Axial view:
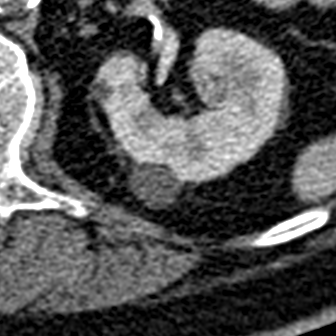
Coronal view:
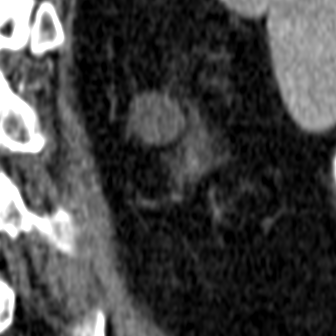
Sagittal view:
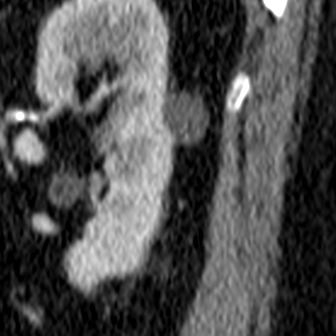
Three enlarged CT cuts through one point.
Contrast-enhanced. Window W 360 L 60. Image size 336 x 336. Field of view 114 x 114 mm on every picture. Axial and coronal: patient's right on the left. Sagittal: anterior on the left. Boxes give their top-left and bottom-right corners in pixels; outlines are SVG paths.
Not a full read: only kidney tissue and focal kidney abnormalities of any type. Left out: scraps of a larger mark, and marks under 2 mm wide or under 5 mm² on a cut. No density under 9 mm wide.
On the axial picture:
Left kidney tissue: outline M209 28H225L227 32L244 35L256 42L262 43V45L271 52H276L279 55L281 64L286 67V102L281 105L279 126L274 133L267 138L258 154L247 163L239 164L233 171H229L223 175L212 176L210 180H204L200 183H188L185 185L182 175L166 161L134 162L126 153V150L119 146L116 135L112 129V123L107 119V112L104 107L112 89L103 81H100V67L109 54L115 52H133L138 55L143 66L141 68V84L143 89L146 94L150 96L151 102L158 113L162 117H173L177 120H192L200 115H204L207 110L218 104V97L214 95L211 83L207 79L199 78L192 69L194 43L199 35L207 32Z.
Lesion of the left kidney, medial part, 0.8 x 0.6 cm, outline M93 81H104L109 86H111L112 92L109 95V98L107 100H95L90 97L87 90L88 86Z. Lesion of the left kidney, posteromedial part, 2.0 x 1.7 cm, outline M137 161H167L182 174L184 187L182 189V194L177 199V204L170 209H151L146 207L126 189V181L129 177V166Z; about 20 HU inside, hypodense to the adjacent parenchyma (125 HU).
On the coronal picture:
On the left, this cut meets only the lesion; it joins the kidney tissue on other slices.
2.0 x 1.9 cm lesion of the left kidney, outline M146 93L166 94L171 98L178 99L182 105L184 120L180 130L163 146H146L135 134L128 132L127 129L126 115L133 99Z.
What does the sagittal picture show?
Left kidney tissue: outline M71 0H154L156 2L168 31L167 60L169 79L167 90L171 94L170 98L164 101L161 112V122L165 130L181 143V146L173 149L171 174L164 192L159 224L155 236L147 247L142 264L128 275H120L105 280L91 289L79 287L69 277L67 255L85 235L95 207L102 200L107 191L108 181L105 157L101 150L100 138L109 109L113 104V101L108 96L106 86L107 83L115 77L116 69L112 64L106 63L94 71L84 72L79 80L75 102L73 105L64 108H50L43 105L38 97L36 89L37 53L40 43V32L43 25L51 17L53 11L59 9L66 1Z.
The left kidney has a lesion of 1.9 x 1.6 cm, posterior part, outline M175 94H199L204 100L209 116V123L203 140L194 147H186L171 137L165 131L161 123V111L164 100Z.
The lesion at x1=124 y1=159 x2=186 y2=211 (axial), x1=124 y1=91 x2=186 y2=149 (coronal) and x1=159 y1=92 x2=211 y2=149 (sagittal) is one and the same: left kidney, posteromedial part, at the junction of the middle third and upper third, 20 mm wide, 16 mm deep and 18 mm tall on these cuts.